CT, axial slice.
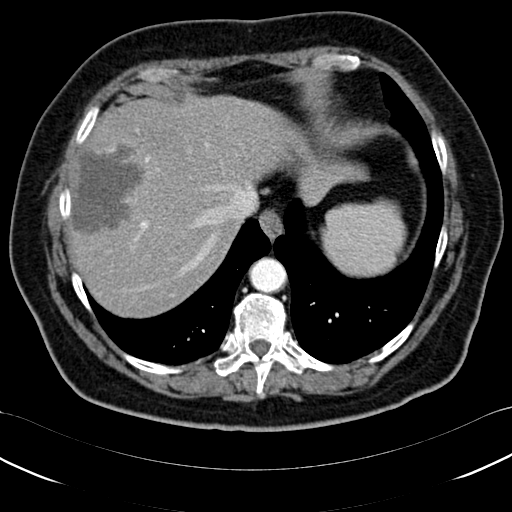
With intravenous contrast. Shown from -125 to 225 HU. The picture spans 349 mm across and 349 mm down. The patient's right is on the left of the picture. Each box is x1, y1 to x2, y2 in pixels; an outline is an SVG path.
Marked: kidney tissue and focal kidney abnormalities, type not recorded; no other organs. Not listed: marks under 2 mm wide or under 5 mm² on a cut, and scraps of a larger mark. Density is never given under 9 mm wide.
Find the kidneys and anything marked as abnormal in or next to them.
This slice is about 3 cm above the level of the kidneys and shows no kidney.